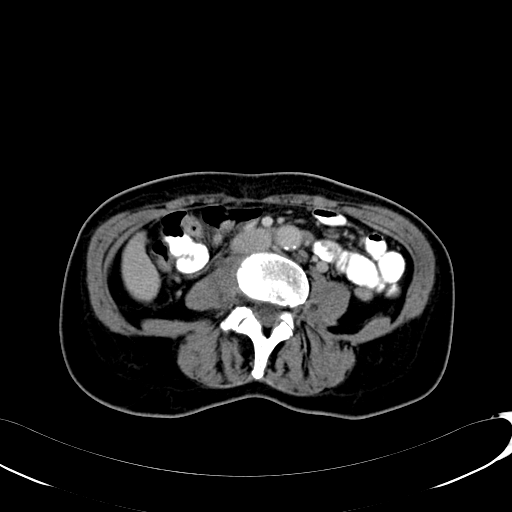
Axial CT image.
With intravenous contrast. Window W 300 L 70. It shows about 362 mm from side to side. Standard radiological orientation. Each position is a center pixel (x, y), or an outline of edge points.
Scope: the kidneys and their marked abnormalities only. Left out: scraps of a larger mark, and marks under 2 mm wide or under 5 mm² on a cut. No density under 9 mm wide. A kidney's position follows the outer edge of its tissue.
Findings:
This slice is less than 3 cm below the level of the kidneys and shows no kidney.